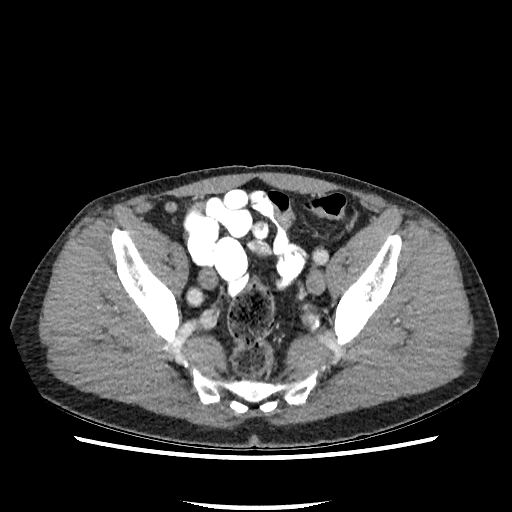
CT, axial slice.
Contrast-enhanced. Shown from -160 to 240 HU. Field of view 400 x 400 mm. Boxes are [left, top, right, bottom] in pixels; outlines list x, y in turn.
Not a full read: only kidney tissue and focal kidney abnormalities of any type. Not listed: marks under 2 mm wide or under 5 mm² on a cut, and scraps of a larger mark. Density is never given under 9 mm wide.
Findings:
This slice is about 14 cm below the level of the kidneys and shows no kidney.